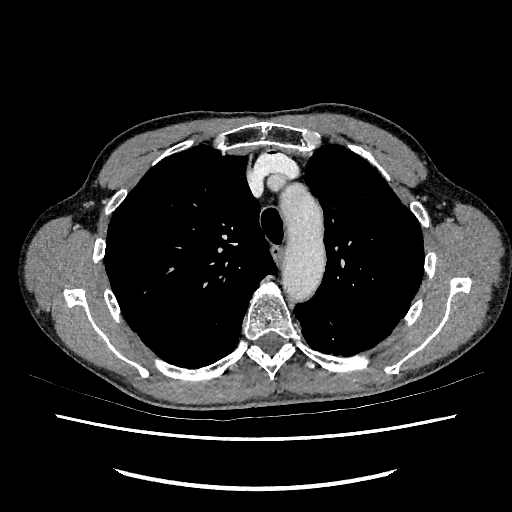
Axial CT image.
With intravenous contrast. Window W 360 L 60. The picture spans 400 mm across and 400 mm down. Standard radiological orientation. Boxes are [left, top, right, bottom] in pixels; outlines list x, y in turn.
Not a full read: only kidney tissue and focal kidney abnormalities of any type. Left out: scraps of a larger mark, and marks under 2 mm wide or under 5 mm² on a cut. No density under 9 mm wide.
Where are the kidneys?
This slice is roughly 20 cm above the level of the kidneys and shows no kidney.
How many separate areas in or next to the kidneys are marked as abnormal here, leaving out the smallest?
None.